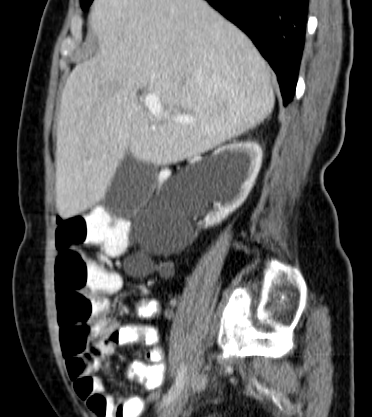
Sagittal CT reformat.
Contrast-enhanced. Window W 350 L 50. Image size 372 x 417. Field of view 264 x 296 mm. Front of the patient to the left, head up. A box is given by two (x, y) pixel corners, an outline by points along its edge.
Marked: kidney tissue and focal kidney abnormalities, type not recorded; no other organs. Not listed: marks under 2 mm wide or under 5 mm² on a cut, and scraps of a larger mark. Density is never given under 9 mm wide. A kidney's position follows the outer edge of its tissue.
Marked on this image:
Right kidney tissue: outline (247, 139) (256, 142) (262, 150) (261, 167) (251, 188) (251, 191) (241, 207) (237, 208) (223, 222) (211, 226) (204, 226) (208, 212) (212, 210) (214, 204) (225, 203) (235, 199) (237, 197) (238, 189) (244, 184) (247, 178) (246, 171) (248, 168) (248, 161) (242, 152) (224, 152) (221, 154) (213, 154) (224, 146).
No focal abnormality is recorded in the right kidney on this cut.